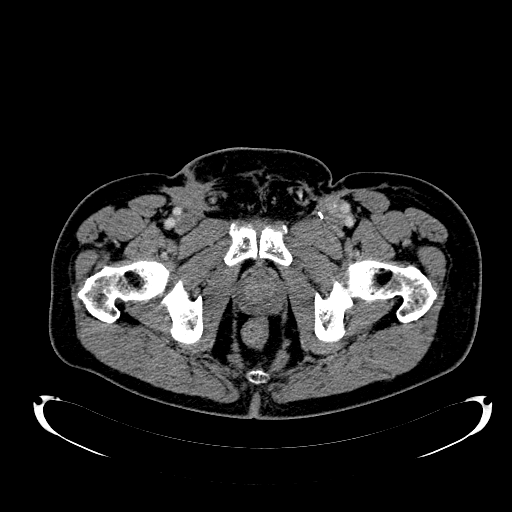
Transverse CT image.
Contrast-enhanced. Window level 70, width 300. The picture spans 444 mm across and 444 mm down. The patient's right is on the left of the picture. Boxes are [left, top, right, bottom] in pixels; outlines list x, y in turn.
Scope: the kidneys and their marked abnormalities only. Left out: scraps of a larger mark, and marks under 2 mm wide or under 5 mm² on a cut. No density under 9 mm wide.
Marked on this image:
The slice lies below the level of the kidneys, by about 19 cm; no kidney tissue is cut.